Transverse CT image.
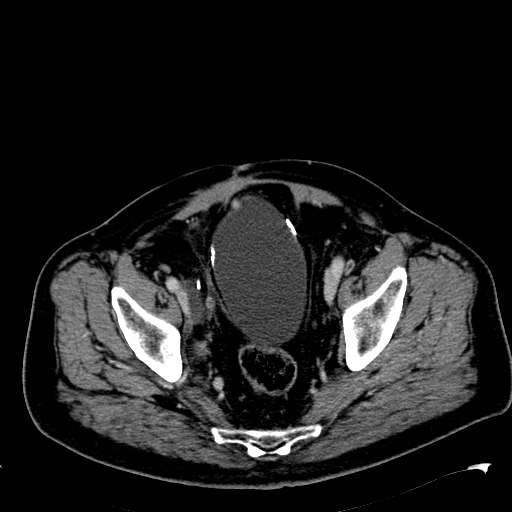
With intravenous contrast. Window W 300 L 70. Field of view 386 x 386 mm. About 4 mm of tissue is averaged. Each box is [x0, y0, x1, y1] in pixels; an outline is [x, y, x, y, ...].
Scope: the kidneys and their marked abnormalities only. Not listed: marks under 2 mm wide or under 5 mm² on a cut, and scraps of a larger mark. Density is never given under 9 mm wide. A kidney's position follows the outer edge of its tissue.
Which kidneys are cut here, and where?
No kidney is on this slice, which lies about 10 cm below the level of the kidney.
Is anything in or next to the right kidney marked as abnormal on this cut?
No.
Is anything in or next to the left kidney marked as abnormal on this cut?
No.